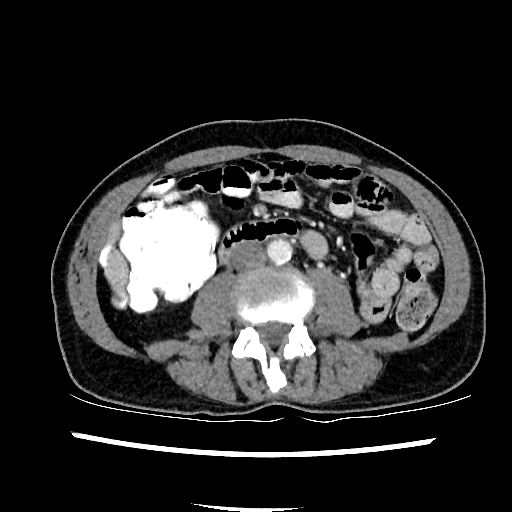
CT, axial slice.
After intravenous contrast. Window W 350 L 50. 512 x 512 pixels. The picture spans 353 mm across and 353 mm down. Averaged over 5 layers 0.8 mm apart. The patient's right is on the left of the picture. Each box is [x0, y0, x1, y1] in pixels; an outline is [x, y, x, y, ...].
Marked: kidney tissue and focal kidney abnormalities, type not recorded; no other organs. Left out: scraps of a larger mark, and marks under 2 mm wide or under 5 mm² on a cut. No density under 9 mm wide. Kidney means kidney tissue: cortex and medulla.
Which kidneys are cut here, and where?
No kidney is on this slice, which lies less than 3 cm below the level of the kidneys.
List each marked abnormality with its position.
None.